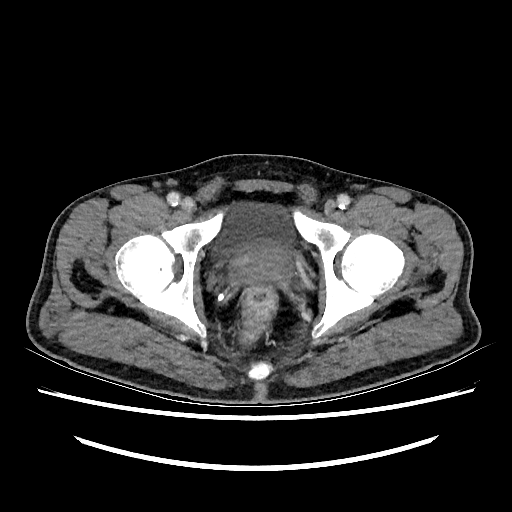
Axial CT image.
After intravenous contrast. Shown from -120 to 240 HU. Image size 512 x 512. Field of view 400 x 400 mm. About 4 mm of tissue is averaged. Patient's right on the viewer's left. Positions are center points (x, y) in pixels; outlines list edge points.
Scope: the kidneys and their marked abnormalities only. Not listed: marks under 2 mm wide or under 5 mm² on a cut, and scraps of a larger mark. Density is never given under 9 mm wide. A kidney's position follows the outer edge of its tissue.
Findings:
No kidney is on this slice, which lies about 17 cm below the level of the kidneys.